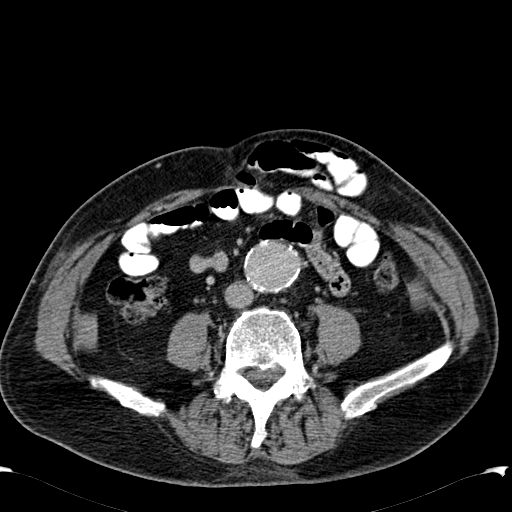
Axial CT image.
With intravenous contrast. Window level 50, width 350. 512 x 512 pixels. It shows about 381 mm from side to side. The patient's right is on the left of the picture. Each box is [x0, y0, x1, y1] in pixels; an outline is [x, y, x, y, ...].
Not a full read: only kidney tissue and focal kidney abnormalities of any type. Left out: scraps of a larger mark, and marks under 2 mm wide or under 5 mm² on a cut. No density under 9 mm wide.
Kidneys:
This slice is about 3 cm below the level of the kidneys and shows no kidney.